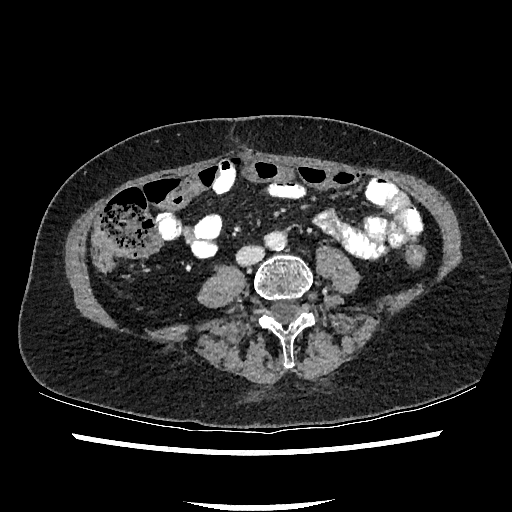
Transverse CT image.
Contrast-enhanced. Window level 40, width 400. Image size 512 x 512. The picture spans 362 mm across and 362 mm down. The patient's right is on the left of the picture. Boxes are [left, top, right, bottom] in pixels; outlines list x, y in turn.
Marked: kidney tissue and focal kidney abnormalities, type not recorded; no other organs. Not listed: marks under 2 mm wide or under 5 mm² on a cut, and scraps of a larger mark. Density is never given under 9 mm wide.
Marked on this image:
No kidney is on this slice, which lies less than 3 cm below the level of the kidneys.